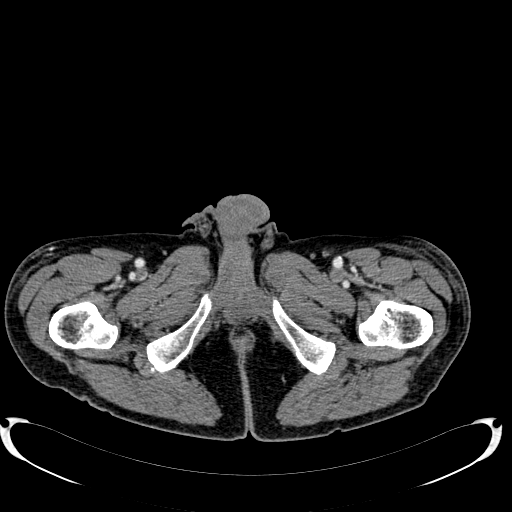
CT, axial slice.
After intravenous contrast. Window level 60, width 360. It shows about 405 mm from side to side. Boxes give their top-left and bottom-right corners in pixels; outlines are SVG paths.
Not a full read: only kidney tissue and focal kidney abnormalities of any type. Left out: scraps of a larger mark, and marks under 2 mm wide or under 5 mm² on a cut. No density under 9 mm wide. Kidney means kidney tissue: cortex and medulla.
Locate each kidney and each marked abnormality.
The slice lies below the level of the kidney, by about 21 cm; no kidney tissue is cut.